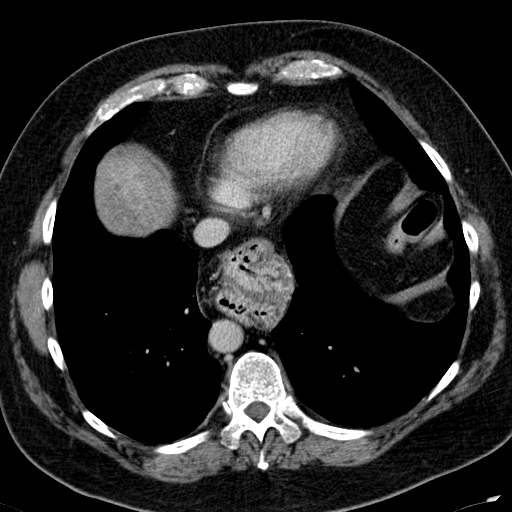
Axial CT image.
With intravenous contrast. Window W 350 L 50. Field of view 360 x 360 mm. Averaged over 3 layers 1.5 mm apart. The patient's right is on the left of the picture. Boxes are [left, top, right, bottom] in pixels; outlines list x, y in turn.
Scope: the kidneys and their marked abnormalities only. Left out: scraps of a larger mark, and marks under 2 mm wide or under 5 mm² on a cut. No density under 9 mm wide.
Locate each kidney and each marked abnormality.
The slice lies above the level of the kidneys, by about 6 cm; no kidney tissue is cut.